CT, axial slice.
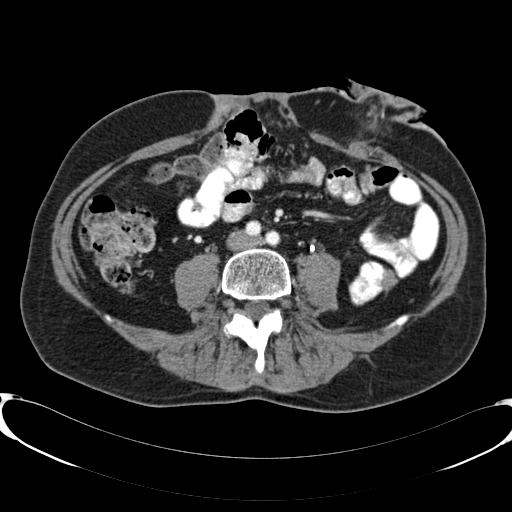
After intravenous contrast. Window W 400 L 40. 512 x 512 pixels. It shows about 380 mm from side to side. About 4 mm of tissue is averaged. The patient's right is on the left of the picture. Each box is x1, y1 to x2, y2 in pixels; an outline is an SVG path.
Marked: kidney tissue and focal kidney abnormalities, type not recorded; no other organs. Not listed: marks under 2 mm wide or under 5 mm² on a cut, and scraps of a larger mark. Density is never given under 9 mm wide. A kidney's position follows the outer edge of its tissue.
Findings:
No kidney is on this slice, which lies about 3 cm below the level of the kidneys.